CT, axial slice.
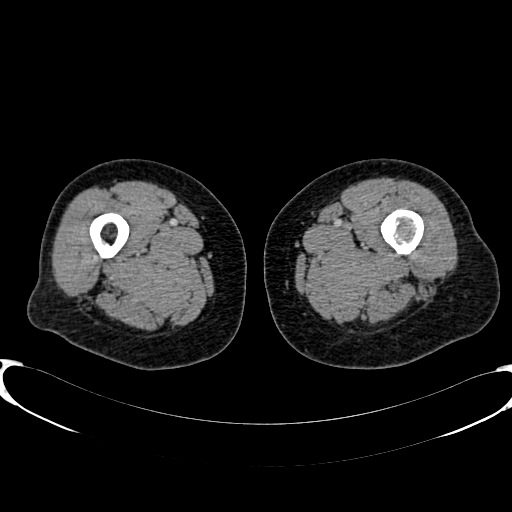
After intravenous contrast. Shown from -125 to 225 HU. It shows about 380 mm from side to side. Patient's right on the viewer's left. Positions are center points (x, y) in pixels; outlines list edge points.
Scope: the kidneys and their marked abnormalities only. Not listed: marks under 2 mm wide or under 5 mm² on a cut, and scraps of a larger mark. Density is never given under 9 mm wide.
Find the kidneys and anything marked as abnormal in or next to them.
The slice lies below the level of the kidneys, by about 29 cm; no kidney tissue is cut.